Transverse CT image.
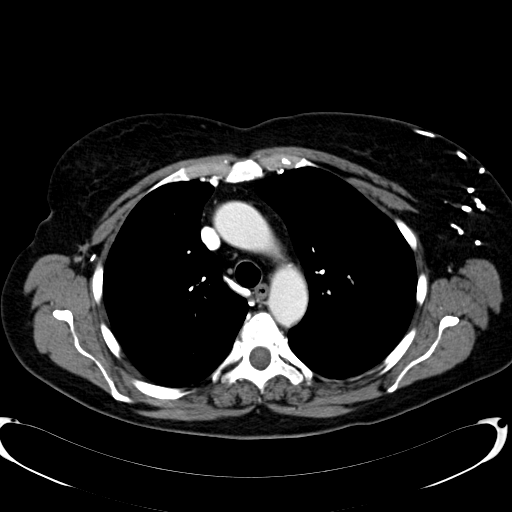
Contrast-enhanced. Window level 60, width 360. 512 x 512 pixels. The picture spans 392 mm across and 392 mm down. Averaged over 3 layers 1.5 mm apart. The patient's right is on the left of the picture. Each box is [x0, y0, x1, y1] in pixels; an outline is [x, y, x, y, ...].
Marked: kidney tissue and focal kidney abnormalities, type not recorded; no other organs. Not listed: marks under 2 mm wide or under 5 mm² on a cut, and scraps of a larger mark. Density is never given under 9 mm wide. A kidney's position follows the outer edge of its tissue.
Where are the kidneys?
The slice lies above the level of the kidneys, by roughly 21 cm; no kidney tissue is cut.
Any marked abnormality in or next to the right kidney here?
No.
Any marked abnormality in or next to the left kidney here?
No.